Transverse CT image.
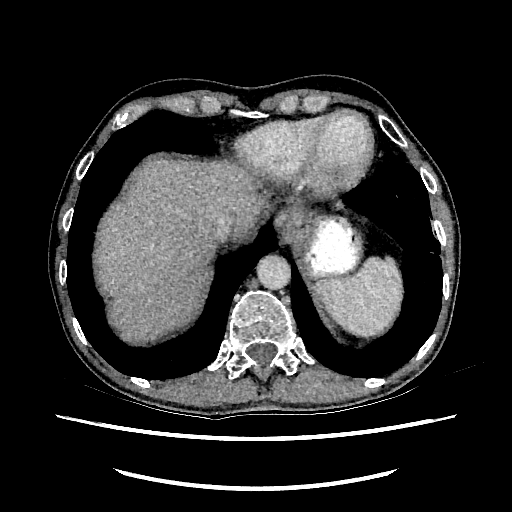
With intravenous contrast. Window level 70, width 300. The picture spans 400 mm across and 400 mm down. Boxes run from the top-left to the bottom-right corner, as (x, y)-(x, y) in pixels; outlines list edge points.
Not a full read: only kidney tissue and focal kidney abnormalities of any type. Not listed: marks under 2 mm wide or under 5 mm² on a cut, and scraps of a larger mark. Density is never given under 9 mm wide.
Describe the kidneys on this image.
The slice lies above the level of the kidneys, by less than 3 cm; no kidney tissue is cut.